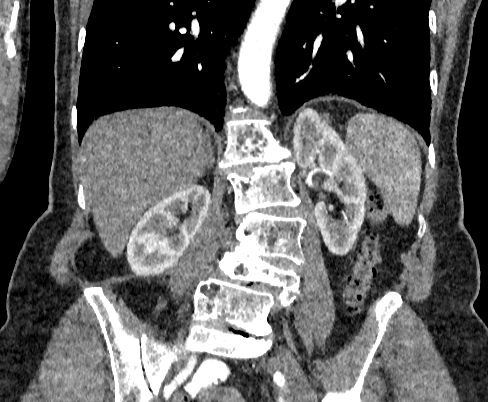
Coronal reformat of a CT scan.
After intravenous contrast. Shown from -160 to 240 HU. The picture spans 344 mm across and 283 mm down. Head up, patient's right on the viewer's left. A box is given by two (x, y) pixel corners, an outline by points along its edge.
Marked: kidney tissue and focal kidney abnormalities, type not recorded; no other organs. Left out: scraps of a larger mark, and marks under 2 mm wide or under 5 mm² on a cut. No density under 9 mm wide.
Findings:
Right kidney (125, 184)-(212, 277). Left kidney (291, 107)-(368, 256).
No abnormality is recorded in either kidney on this cut.